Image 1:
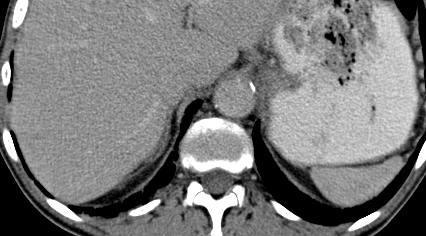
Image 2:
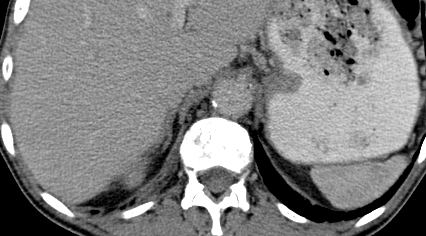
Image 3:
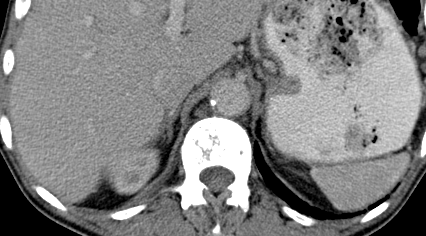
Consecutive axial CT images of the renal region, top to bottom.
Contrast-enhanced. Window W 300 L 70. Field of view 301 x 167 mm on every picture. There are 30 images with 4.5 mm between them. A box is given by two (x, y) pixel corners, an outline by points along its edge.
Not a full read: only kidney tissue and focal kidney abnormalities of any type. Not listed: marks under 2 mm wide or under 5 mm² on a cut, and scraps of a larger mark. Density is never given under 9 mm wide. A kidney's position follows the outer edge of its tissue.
The right kidney comes into view on image 2. On image 2, right kidney (120, 161)-(148, 192). Images 1 to 3: no lesion recorded.
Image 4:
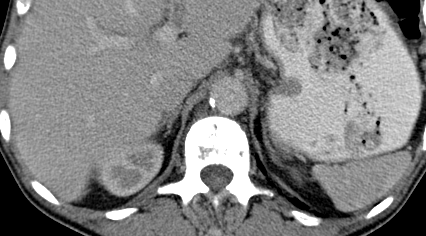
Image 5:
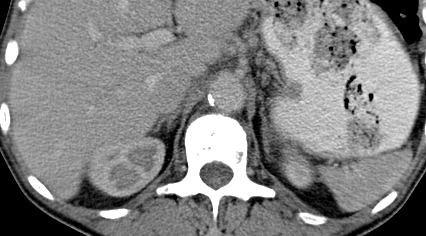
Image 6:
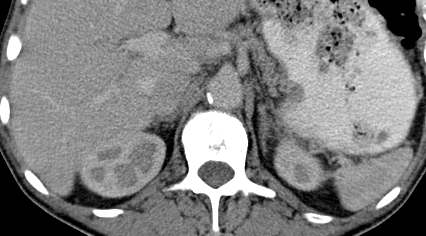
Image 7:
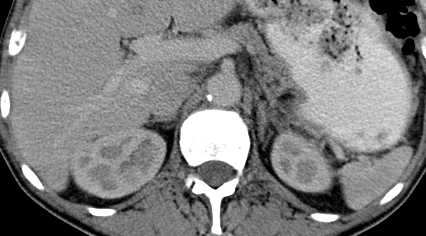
The left kidney comes into view on image 5. On image 7, right kidney (70, 127)-(168, 200) and left kidney (270, 130)-(334, 195). Images 4 to 7: no lesion recorded.
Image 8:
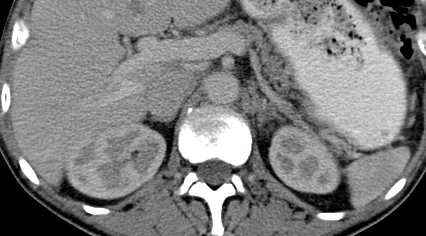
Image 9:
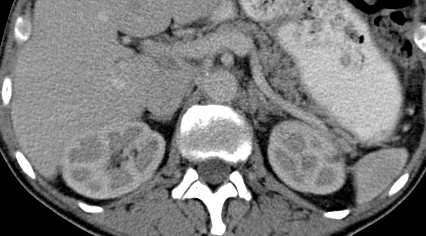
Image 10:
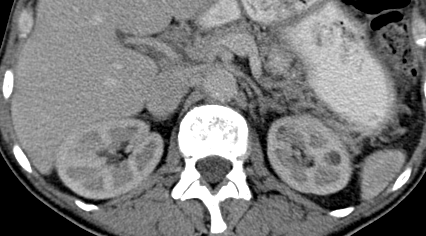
Image 8: right kidney (65, 123)-(168, 201) and left kidney (267, 123)-(342, 196). The left kidney shows a lesion that goes on past image 10.
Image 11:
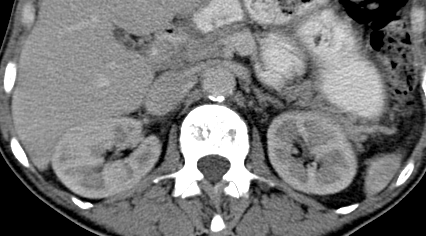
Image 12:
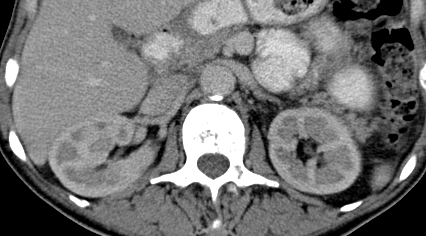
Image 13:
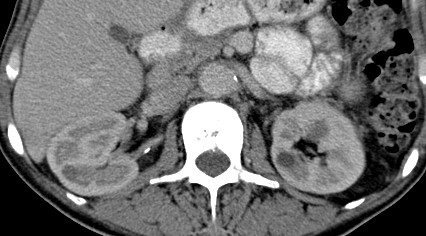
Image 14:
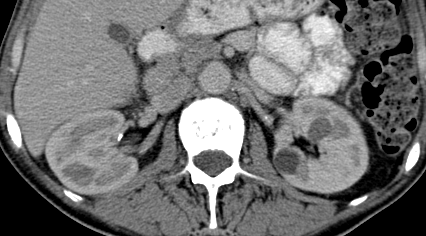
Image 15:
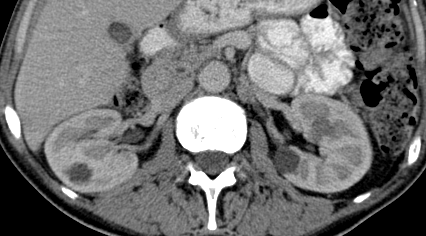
Image 13: right kidney (45, 109)-(140, 198) and left kidney (269, 100)-(367, 196). 12 x 10 mm lesion of the left kidney, lateral part, at the junction of the mid portion and upper pole, on images 9 to 11, widest on image 10 at (324, 150)-(342, 167); mean about 25 HU, darker than the nearby kidney tissue (about 100 HU). The left kidney has a lesion of 13 x 12 mm, anterior mid portion, seen from image 13 to 15; on image 14 it is at (311, 119)-(330, 139); average density 40 HU, hypodense to the adjacent parenchyma (85 HU). A lesion on the right continues beyond image 15. Another lesion on the left continues beyond image 15.
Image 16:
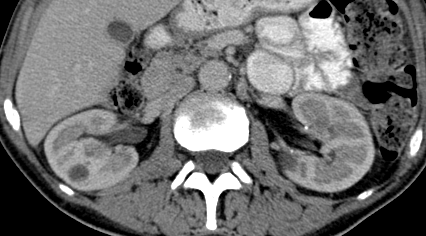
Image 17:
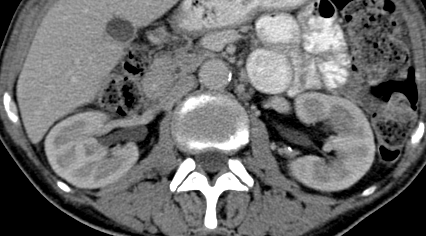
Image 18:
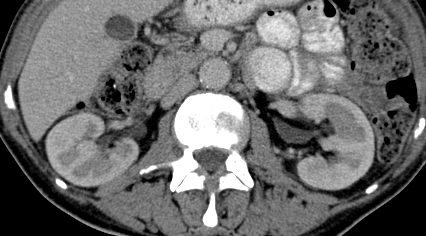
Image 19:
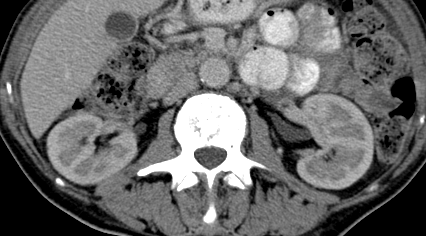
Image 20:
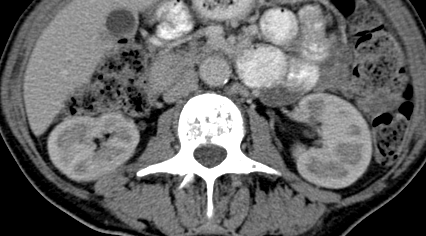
Image 18: right kidney (44, 111)-(141, 188) and left kidney (295, 92)-(377, 192). The left kidney has a lesion of 20 x 18 mm, medial part, at the junction of the mid portion and upper pole, seen from image 13 to 16; on image 15 it is at outline (281, 147) (288, 147) (290, 150) (293, 151) (299, 156) (299, 164) (296, 170) (294, 172) (290, 173) (288, 172) (282, 175) (279, 171) (277, 172) (274, 162) (275, 160) (274, 158) (276, 152) (278, 148); mean about 5 HU, near water density. Lesion of the right kidney, posterior mid portion, 18 x 15 mm, seen from image 14 to 16; on image 15 it is at outline (75, 163) (85, 163) (87, 164) (90, 169) (93, 170) (92, 172) (92, 177) (89, 182) (77, 184) (71, 182) (69, 180) (69, 177) (67, 175) (67, 170); about 15 HU inside, close to water in density, hypodense to the adjacent parenchyma (110 HU).
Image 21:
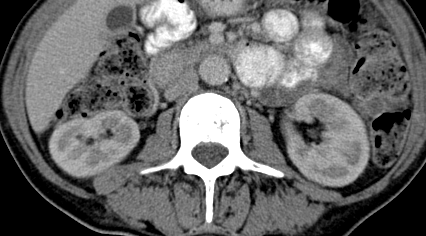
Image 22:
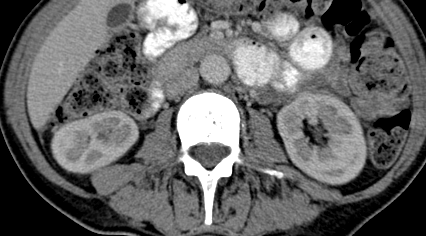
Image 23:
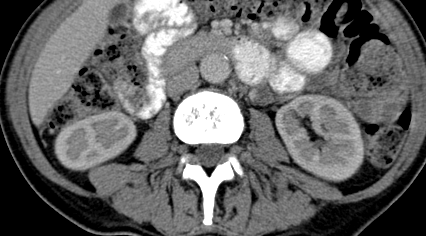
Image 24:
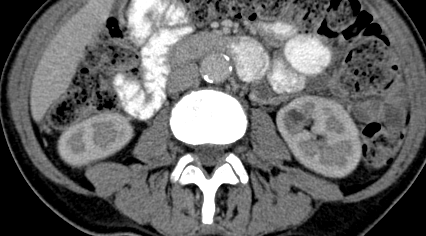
Image 22: right kidney (50, 109)-(141, 176) and left kidney (275, 89)-(368, 188). The left kidney shows a lesion that goes on past image 24.
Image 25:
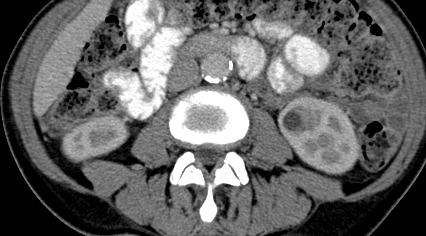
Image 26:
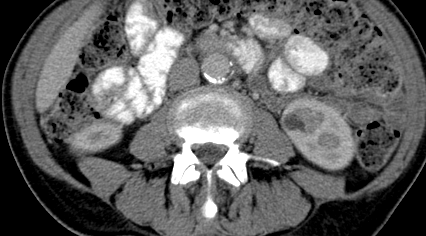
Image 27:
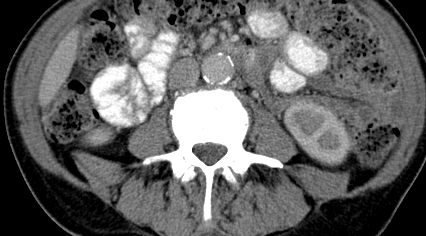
Image 26: right kidney (68, 119)-(124, 156) and left kidney (279, 98)-(355, 171). The left kidney has a lesion of 17 x 13 mm, medial lower pole, on images 23 to 26, widest on image 25 at (282, 110)-(306, 132); average density 5 HU, close to water in density. The right kidney ends on image 27.
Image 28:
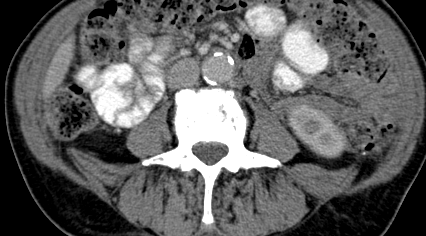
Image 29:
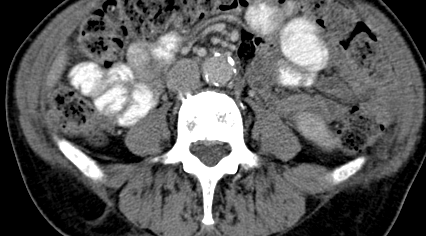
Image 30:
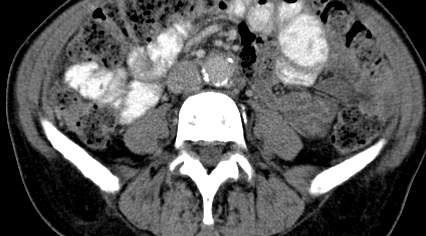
On image 28, left kidney (288, 103)-(347, 161). Images 28 to 30: no lesion recorded. The left kidney ends on image 29.
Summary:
Right kidney: about 12.5 cm long, about 230 mL of kidney tissue, one marked lesion seen on these images.
The left kidney measures about 12 cm from pole to pole (tissue volume about 240 mL), with four marked lesions.